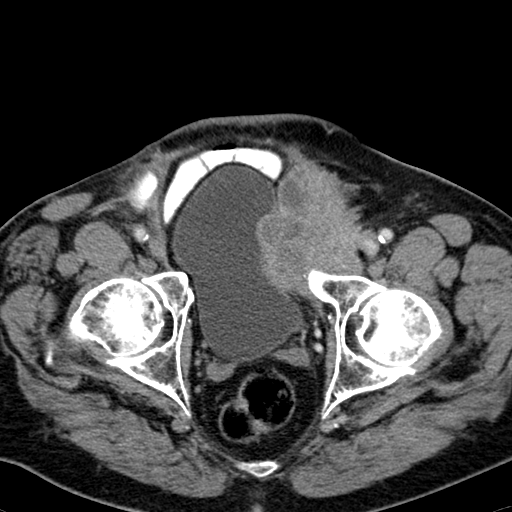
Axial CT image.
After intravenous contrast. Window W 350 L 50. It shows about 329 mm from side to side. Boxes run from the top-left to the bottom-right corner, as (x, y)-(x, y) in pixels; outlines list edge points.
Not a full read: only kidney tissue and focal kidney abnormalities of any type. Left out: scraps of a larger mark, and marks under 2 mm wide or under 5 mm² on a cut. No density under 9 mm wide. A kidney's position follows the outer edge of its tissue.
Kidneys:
No kidney is on this slice, which lies about 15 cm below the level of the kidneys.